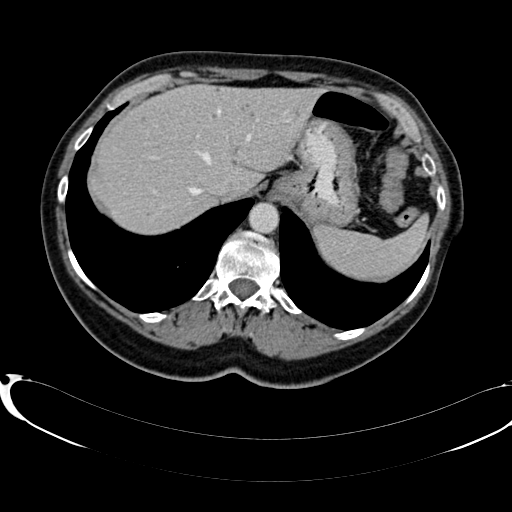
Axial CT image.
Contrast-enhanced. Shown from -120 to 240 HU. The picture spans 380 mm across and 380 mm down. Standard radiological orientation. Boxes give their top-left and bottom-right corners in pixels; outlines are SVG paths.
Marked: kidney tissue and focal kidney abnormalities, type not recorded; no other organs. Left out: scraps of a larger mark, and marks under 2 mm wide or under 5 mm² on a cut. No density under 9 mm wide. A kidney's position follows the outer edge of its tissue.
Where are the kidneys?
This slice is about 4 cm above the level of the kidneys and shows no kidney.
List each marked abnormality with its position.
None.